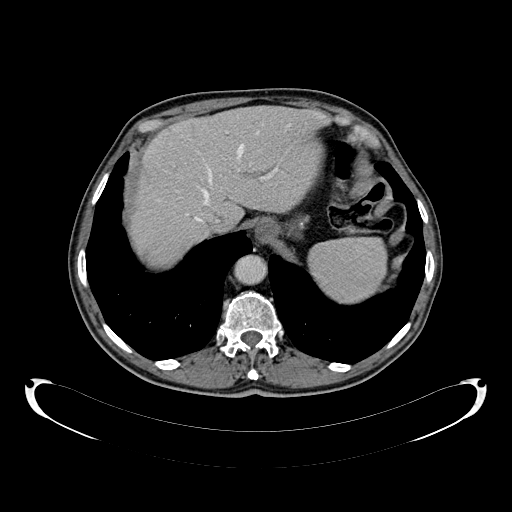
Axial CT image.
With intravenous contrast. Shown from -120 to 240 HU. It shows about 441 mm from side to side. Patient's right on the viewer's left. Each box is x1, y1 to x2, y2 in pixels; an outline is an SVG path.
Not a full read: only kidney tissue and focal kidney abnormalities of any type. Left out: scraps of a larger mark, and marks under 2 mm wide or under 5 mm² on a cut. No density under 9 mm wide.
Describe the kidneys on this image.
This slice is less than 3 cm above the level of the kidneys and shows no kidney.